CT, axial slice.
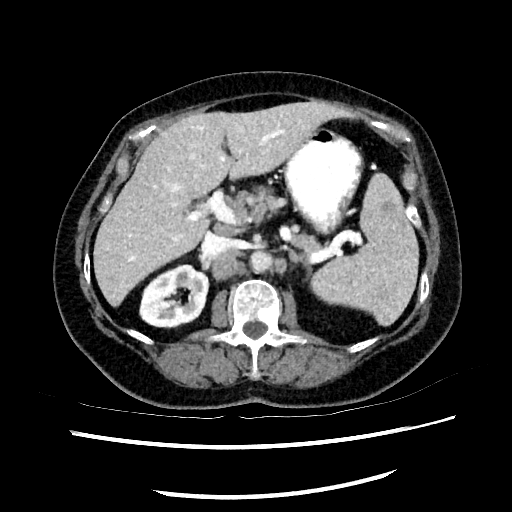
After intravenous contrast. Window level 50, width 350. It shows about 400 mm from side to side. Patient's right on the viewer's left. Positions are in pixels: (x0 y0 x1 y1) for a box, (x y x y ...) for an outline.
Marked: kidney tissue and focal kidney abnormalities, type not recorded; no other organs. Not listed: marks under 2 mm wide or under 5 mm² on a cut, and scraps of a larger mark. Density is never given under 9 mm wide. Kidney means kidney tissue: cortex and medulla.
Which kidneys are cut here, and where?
Right kidney (138 263 210 329). The left kidney ends at about this level.
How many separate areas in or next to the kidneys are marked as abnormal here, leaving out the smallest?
None to list on this cut.